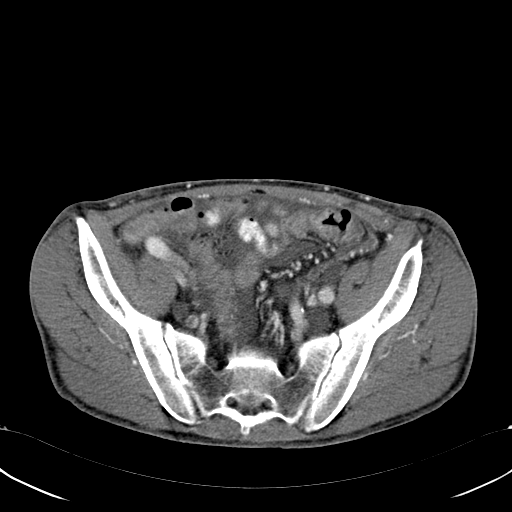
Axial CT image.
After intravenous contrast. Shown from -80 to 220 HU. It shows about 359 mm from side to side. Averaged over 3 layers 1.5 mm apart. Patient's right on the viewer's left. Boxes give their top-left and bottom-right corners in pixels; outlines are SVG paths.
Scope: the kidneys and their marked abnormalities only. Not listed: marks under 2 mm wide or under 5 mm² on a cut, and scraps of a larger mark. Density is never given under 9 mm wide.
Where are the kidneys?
The slice lies below the level of the kidney, by about 8 cm; no kidney tissue is cut.
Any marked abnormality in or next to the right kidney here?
No.
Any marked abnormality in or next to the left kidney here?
No.